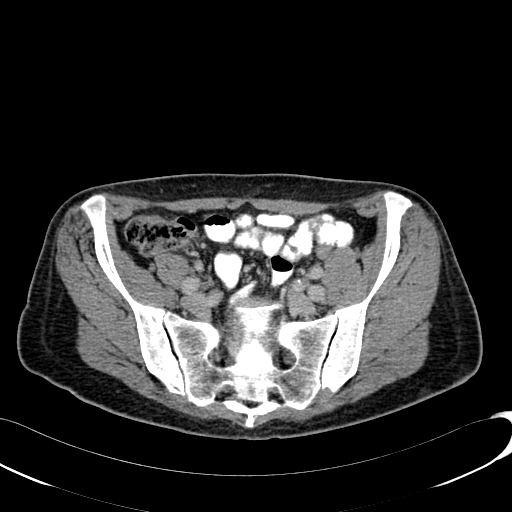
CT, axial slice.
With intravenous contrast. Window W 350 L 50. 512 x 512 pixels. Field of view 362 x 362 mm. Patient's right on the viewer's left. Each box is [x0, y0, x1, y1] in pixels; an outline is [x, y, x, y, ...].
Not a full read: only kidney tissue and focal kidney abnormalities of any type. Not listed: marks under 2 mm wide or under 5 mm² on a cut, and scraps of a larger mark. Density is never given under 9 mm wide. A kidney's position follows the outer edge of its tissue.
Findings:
No kidney is on this slice, which lies roughly 10 cm below the level of the kidneys.